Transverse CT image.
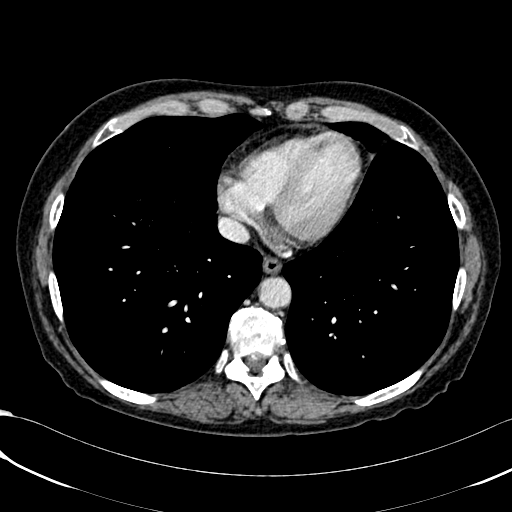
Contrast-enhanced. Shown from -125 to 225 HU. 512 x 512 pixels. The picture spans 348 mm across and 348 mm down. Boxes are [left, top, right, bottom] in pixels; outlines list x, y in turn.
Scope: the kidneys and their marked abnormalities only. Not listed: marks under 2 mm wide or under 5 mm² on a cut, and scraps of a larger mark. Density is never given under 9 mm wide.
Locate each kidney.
No kidney is on this slice, which lies about 7 cm above the level of the kidneys.
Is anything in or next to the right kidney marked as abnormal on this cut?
No.
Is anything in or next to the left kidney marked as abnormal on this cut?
No.